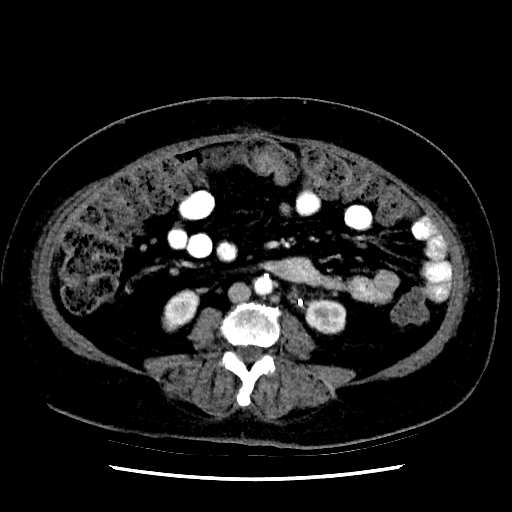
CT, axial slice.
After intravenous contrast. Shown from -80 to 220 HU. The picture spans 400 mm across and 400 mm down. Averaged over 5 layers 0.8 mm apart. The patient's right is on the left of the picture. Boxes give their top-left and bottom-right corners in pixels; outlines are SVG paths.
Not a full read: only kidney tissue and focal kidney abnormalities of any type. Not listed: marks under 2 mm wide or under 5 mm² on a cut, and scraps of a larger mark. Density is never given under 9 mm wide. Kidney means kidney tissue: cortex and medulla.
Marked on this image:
Right kidney x1=161 y1=287 x2=202 y2=334, cut through its lower pole. The left renal parenchyma is at x1=303 y1=298 x2=349 y2=336; the slice crosses its lower pole.
No focal abnormality is marked in either kidney on this image.